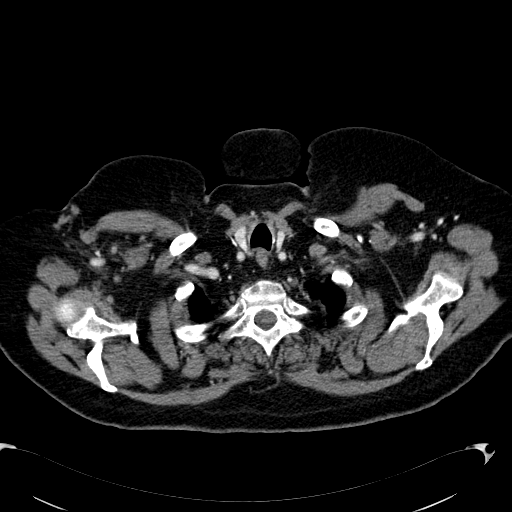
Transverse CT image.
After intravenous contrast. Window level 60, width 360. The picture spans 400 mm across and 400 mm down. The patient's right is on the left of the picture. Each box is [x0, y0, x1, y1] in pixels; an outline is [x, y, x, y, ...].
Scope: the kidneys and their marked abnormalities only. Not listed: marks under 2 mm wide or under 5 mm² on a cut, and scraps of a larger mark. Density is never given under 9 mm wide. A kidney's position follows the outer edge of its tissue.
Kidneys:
This slice is roughly 24 cm above the level of the kidneys and shows no kidney.